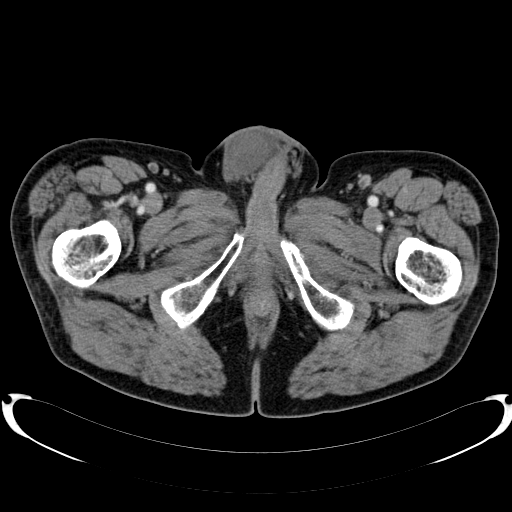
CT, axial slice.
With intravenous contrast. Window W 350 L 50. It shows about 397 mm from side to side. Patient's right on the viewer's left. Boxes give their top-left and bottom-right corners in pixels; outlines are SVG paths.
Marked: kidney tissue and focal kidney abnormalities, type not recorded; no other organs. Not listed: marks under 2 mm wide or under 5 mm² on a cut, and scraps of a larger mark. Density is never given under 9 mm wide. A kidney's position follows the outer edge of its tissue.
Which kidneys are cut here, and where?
The slice lies below the level of the kidneys, by about 22 cm; no kidney tissue is cut.
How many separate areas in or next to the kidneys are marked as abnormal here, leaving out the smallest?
None.